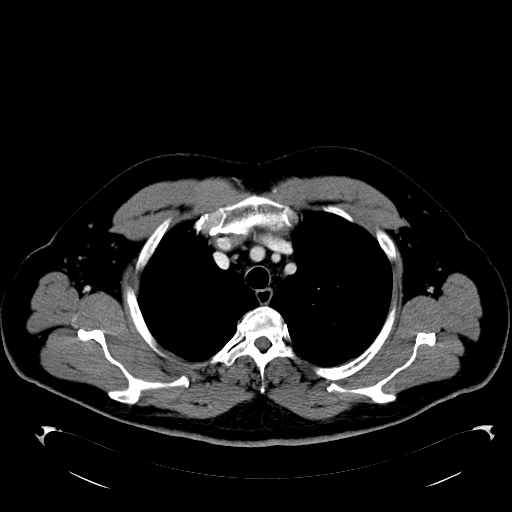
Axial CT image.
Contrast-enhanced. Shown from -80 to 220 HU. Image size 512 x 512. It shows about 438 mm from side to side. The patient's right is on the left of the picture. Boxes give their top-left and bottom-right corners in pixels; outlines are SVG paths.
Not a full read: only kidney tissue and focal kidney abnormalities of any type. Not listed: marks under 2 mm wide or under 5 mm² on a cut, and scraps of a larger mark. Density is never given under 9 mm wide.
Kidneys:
This slice is roughly 24 cm above the level of the kidneys and shows no kidney.